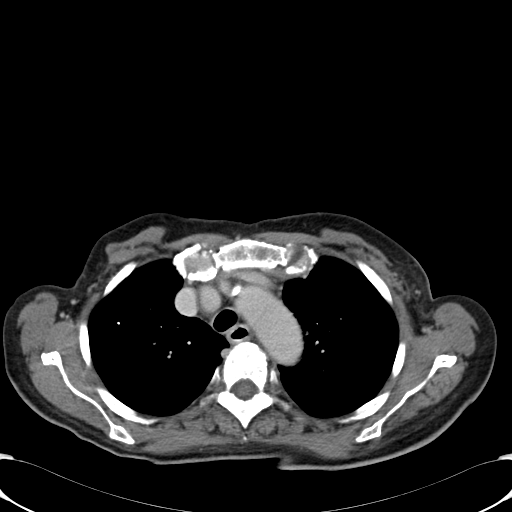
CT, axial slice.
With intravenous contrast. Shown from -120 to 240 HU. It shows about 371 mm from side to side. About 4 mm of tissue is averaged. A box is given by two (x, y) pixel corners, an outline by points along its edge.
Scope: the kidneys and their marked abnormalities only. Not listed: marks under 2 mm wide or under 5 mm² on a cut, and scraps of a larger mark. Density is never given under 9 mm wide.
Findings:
No kidney is on this slice, which lies about 24 cm above the level of the kidneys.